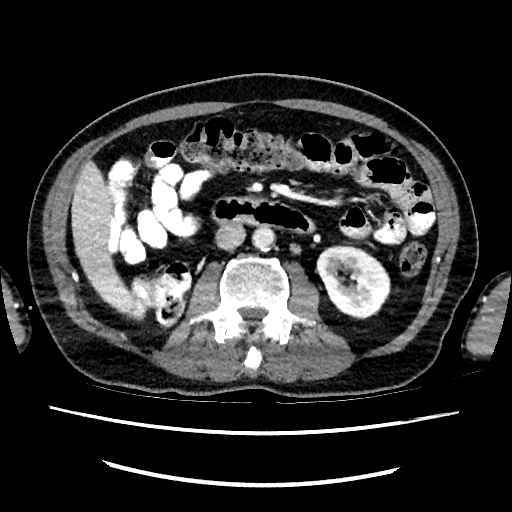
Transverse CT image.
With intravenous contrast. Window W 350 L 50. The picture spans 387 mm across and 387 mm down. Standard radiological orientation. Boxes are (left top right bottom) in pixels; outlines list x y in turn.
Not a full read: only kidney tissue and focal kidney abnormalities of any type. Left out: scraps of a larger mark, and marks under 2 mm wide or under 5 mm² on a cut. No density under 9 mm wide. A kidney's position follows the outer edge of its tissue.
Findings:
The right renal fossa holds no kidney. Left kidney tissue: outline (333 246 351 246 355 247 356 249 365 251 367 254 369 254 371 257 373 257 380 263 382 268 388 275 388 295 386 296 381 307 374 314 367 316 366 318 357 318 356 316 345 314 329 298 327 289 325 288 323 280 321 279 316 267 319 255 328 247); the slice crosses its lower pole.
The left kidney shows no marked focal lesion here.